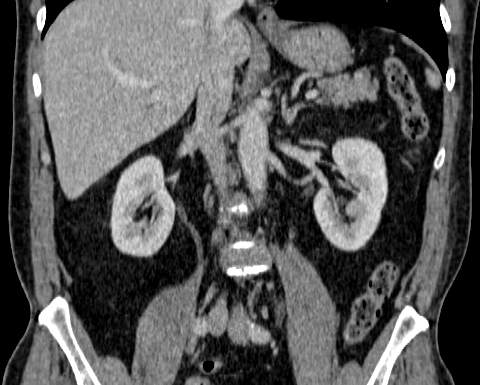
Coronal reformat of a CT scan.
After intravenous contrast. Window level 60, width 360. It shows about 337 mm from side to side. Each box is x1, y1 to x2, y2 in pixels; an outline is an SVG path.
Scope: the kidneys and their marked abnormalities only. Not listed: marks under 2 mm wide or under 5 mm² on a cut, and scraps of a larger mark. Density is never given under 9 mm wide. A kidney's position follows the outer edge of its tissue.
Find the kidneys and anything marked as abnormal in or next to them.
Right kidney tissue: outline M146 156H154L161 161L163 171V185L168 191L169 195L172 197V200L175 204V215L173 218V227L158 252L154 253L151 257H130L125 253L121 252L116 247L113 241L111 229L113 197L118 187L122 173L132 163Z. Left kidney tissue: outline M347 137H360L365 141H371L382 150L384 163L386 165L387 197L386 203L383 207L380 216L379 224L370 240L364 245L363 248H361L357 252H345L343 250L336 248L335 245L328 240L323 233L317 222L316 215L314 212L315 197L322 186L324 184H328L330 186L332 194L335 197L337 212L340 217L346 222H351L353 220L347 213L346 206L356 196L357 190L347 183L345 177L342 175V173L336 166L332 152L333 146L337 141L345 139Z.
No focal abnormality is marked in either kidney on this image.